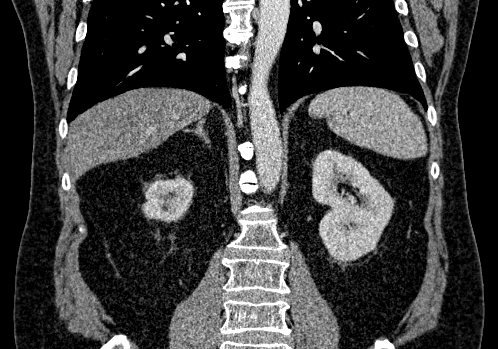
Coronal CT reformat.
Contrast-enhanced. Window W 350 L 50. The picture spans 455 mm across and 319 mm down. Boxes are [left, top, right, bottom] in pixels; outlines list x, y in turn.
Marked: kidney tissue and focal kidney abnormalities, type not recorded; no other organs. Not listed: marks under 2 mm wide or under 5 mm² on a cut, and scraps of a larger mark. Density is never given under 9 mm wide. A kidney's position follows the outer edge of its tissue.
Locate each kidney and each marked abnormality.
The right renal parenchyma is at [140, 174, 195, 225]. Left kidney tissue: [310, 147, 396, 262].
No focal abnormality is marked in either kidney on this image.